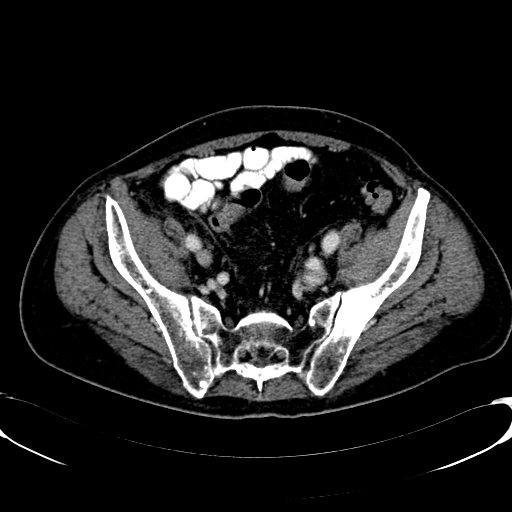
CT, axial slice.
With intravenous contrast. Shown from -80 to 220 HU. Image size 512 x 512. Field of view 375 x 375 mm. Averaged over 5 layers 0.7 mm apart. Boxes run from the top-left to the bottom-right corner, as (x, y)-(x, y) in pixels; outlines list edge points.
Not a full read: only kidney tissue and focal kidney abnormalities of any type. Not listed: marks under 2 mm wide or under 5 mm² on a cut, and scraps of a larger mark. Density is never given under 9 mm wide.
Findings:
This slice is about 10 cm below the level of the kidneys and shows no kidney.